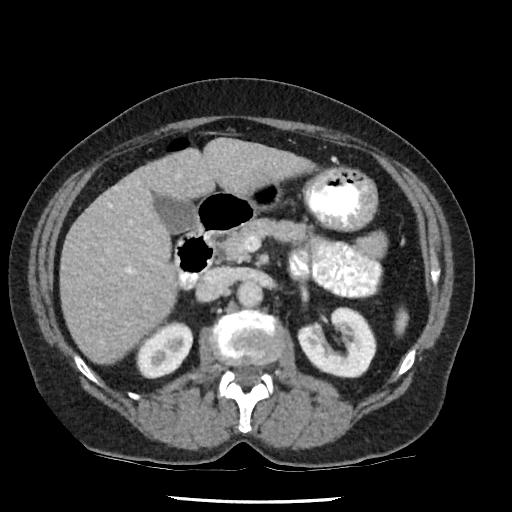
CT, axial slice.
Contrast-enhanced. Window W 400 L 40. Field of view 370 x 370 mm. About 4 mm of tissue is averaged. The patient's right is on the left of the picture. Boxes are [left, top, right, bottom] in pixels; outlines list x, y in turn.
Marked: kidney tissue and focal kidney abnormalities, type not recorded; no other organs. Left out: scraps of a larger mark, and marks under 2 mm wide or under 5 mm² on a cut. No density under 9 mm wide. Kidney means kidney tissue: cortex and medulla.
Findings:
Right kidney tissue: [136, 323, 195, 379]; the slice crosses its upper third. Left kidney [297, 306, 377, 379].
No lesion is recorded in either kidney on this cut.